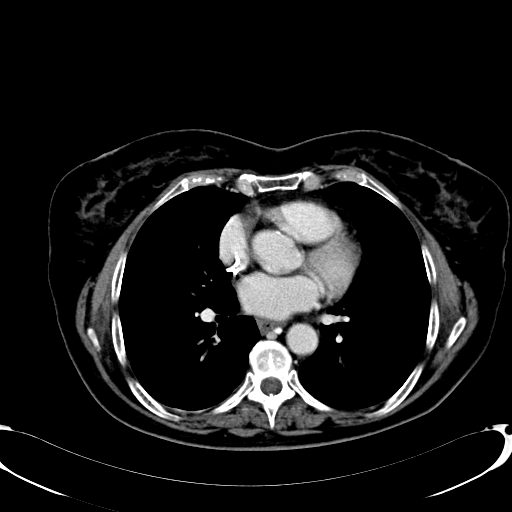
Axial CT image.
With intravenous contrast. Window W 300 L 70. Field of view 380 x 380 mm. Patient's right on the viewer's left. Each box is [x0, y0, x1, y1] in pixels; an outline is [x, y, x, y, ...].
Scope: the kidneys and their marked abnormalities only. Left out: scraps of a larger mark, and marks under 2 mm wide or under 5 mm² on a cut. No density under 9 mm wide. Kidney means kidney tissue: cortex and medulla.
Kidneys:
This slice is roughly 11 cm above the level of the kidneys and shows no kidney.